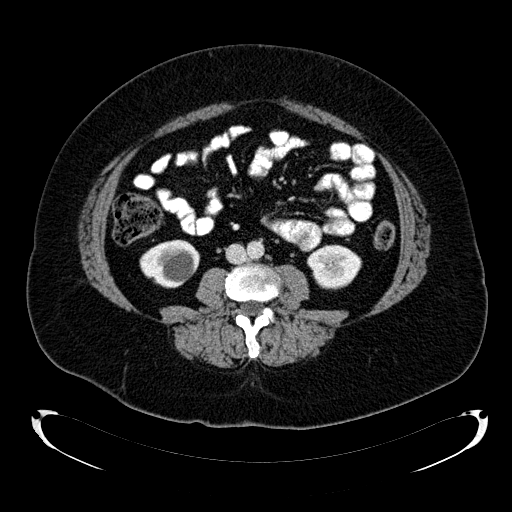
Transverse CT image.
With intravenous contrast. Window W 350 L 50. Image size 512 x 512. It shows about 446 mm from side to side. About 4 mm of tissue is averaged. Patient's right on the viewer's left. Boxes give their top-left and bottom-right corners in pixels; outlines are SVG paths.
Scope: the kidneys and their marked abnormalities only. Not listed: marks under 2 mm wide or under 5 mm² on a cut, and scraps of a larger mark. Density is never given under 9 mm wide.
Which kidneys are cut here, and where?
Right kidney tissue: outline M172 240H182L191 245L199 253L200 262L199 266L194 268V259L192 255L185 250H182L175 256L166 260L163 268V276L168 281L181 282L179 286L175 288H169L159 284H155L153 278L152 277L149 279L146 276L145 273L142 271L141 258L150 249L158 245H161L162 243L170 242Z, cut through its lower pole. Left kidney tissue: outline M325 246H341L348 248L353 253H355L362 261V265L360 266V269L356 277L347 286L340 288H324L321 287L313 277L311 268L308 265V258L316 250Z, cut through its lower pole.
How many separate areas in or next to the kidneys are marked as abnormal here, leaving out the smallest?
One.
- Abnormality of the right kidney, medial part, 32 by 25 mm, outline M181 250H186L190 252L194 258L193 274L188 280L184 282L167 281L163 277L164 262L165 260L174 256Z; about 15 HU inside, hypodense to the adjacent parenchyma (160 HU).
The left kidney shows no marked abnormality here.